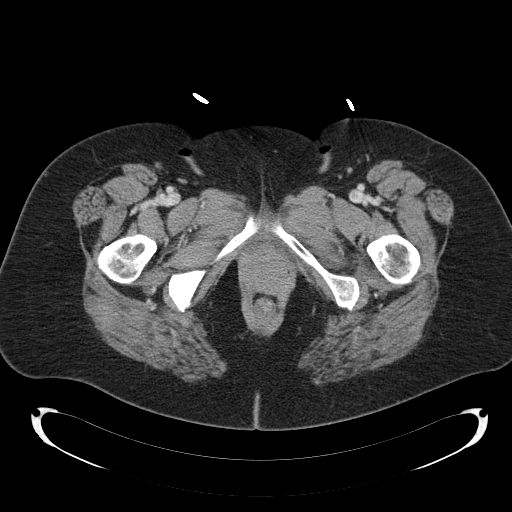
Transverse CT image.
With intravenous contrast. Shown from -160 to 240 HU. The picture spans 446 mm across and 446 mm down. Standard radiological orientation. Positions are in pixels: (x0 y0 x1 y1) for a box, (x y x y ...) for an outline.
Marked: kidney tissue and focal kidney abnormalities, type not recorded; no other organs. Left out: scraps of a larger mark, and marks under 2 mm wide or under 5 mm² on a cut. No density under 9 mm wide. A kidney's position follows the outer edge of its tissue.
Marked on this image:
No kidney is on this slice, which lies about 20 cm below the level of the kidneys.